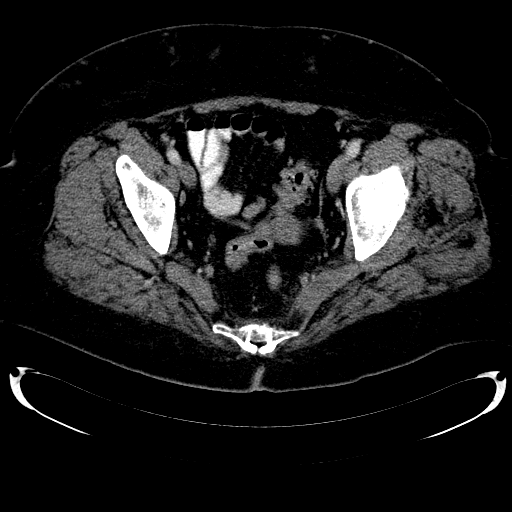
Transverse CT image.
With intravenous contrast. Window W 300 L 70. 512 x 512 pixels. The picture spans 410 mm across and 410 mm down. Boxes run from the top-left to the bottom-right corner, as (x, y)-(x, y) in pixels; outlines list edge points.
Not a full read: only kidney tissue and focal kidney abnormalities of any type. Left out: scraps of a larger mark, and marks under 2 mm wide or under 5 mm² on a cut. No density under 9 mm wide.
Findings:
The slice lies below the level of the kidney, by roughly 12 cm; no kidney tissue is cut.